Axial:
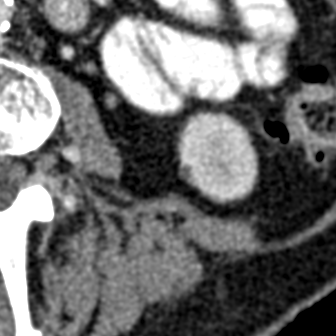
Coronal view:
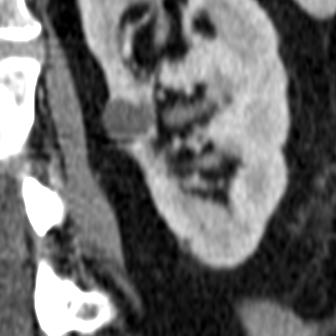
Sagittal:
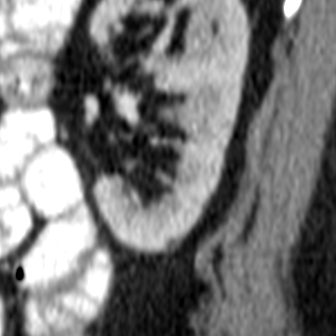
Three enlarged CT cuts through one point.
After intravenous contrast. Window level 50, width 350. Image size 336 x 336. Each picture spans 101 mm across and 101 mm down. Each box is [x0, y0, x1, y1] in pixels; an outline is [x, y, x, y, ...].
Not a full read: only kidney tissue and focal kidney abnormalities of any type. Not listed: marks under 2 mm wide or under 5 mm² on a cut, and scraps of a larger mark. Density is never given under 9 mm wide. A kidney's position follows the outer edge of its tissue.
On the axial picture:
Left kidney tissue: outline [197, 113, 230, 115, 250, 135, 253, 149, 257, 151, 257, 181, 253, 183, 253, 190, 250, 195, 234, 198, 232, 202, 218, 202, 216, 198, 204, 195, 200, 189, 195, 188, 190, 183, 190, 168, 182, 166, 181, 159, 177, 157, 177, 135, 181, 133, 184, 122, 191, 115], cut through its lower third.
- Lesion of the left kidney, at [177, 164, 192, 182]; under 5 mm on this cut.
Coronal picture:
Left kidney tissue: in two parts, outline [79, 0, 135, 0, 121, 22, 123, 32, 122, 49, 137, 76, 153, 85, 152, 104, 132, 104, 124, 99, 113, 99, 110, 97, 105, 76, 87, 43, 84, 23, 80, 16] and outline [187, 0, 253, 0, 260, 6, 272, 23, 273, 30, 277, 35, 280, 55, 287, 71, 289, 132, 284, 148, 286, 167, 284, 197, 267, 221, 264, 237, 251, 256, 236, 269, 211, 269, 193, 257, 190, 252, 189, 242, 187, 240, 182, 241, 176, 237, 174, 231, 156, 208, 150, 197, 144, 172, 127, 147, 136, 138, 146, 133, 152, 124, 156, 124, 155, 150, 166, 160, 179, 178, 188, 179, 193, 175, 198, 175, 202, 190, 210, 198, 222, 200, 228, 195, 233, 162, 228, 158, 219, 158, 212, 167, 206, 167, 206, 160, 211, 152, 205, 140, 207, 100, 198, 90, 184, 95, 176, 90, 166, 89, 163, 83, 163, 73, 166, 65, 169, 62, 182, 60, 195, 44, 211, 31, 208, 21, 202, 15, 191, 16, 188, 13] (partly outside the picture).
- Lesion of the left kidney, medial middle third, 16 by 15 mm, at [99, 97, 157, 150].
- Left renal lesion, at [177, 237, 193, 254]; under 5 mm on this cut.
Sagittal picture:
Left kidney tissue: in two parts, outline [106, 0, 154, 0, 151, 3, 141, 4, 134, 9, 127, 16, 119, 31, 112, 37, 111, 46, 107, 49, 99, 49, 93, 42, 92, 26, 94, 17, 99, 11, 100, 5] and outline [175, 0, 239, 0, 244, 5, 245, 11, 249, 16, 247, 62, 235, 120, 230, 130, 230, 138, 222, 163, 222, 169, 200, 218, 194, 227, 181, 239, 171, 242, 160, 252, 137, 252, 124, 247, 107, 227, 96, 206, 95, 187, 98, 179, 104, 175, 112, 175, 121, 179, 141, 199, 147, 202, 159, 198, 175, 175, 177, 156, 184, 137, 177, 121, 177, 101, 158, 83, 165, 62, 183, 47, 184, 36, 187, 31, 188, 16, 183, 9, 177, 6] (partly outside the picture).
- Left renal lesion, at [165, 239, 181, 253]; under 5 mm on this cut.
The lesion at [177, 164, 192, 182] (axial), [177, 237, 193, 254] (coronal) and [165, 239, 181, 253] (sagittal) is one and the same: left kidney, posteromedial lower third, axial size under 5 mm.